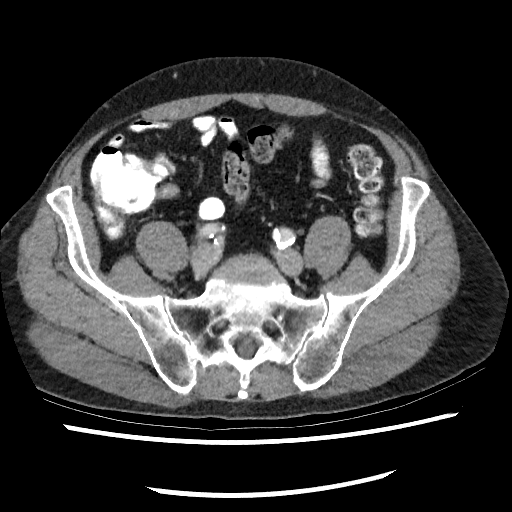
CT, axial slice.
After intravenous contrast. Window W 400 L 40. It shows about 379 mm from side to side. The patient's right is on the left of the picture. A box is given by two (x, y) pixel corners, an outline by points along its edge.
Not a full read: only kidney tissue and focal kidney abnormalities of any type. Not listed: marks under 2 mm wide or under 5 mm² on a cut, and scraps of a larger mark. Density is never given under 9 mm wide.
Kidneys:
No kidney is on this slice, which lies roughly 9 cm below the level of the kidneys.